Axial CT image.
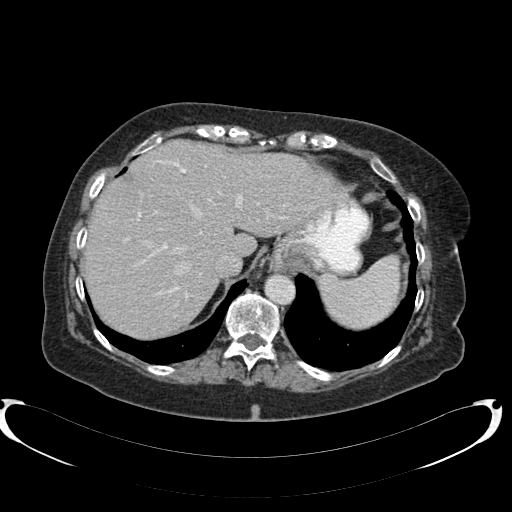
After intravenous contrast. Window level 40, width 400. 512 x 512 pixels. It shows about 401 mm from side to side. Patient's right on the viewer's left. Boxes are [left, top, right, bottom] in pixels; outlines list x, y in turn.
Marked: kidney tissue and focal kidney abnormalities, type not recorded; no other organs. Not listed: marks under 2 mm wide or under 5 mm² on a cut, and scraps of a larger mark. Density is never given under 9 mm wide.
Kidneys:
No kidney is on this slice, which lies roughly 3 cm above the level of the kidneys.